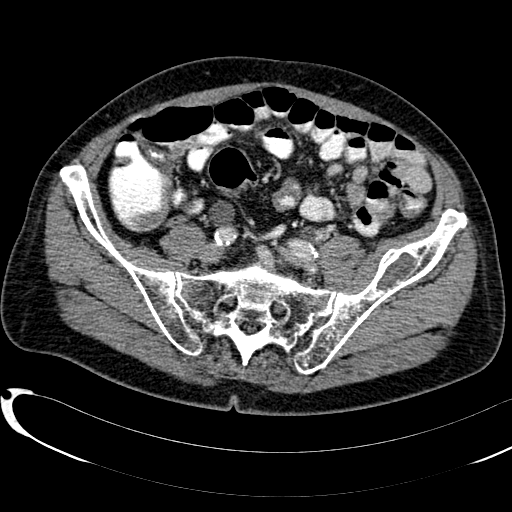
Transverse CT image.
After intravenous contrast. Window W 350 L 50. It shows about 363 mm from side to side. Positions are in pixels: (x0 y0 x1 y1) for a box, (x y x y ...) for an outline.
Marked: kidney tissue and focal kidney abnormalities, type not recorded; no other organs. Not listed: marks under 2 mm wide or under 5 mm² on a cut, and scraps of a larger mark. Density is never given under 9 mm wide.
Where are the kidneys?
The slice lies below the level of the kidneys, by roughly 4 cm; no kidney tissue is cut.
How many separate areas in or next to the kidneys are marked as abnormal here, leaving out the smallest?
None.